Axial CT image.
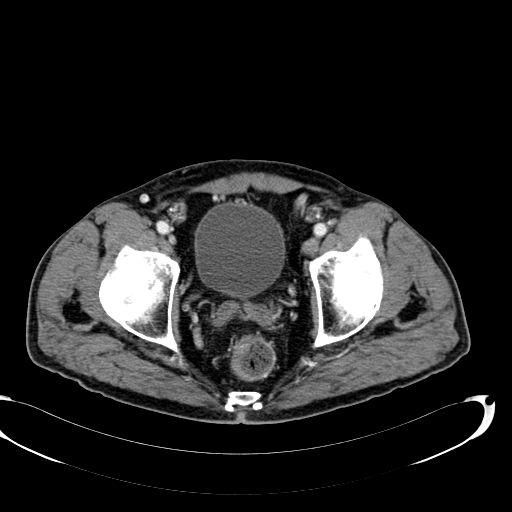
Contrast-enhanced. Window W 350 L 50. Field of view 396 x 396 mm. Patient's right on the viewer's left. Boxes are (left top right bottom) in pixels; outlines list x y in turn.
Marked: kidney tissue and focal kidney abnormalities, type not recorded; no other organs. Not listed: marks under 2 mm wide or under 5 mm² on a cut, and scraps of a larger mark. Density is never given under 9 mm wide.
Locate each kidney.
The slice lies below the level of the kidney, by about 15 cm; no kidney tissue is cut.
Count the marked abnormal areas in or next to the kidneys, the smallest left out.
None.